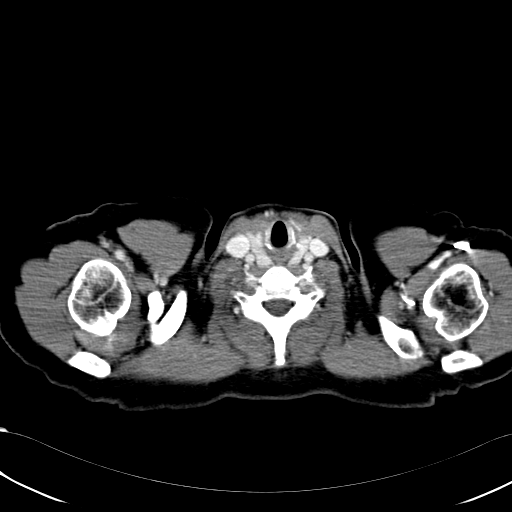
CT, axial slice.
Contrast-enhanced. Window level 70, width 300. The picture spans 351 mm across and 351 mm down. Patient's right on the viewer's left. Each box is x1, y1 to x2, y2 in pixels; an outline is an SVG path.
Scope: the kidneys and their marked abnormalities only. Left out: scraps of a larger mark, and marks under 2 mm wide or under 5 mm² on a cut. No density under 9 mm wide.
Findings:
This slice is about 25 cm above the level of the kidneys and shows no kidney.